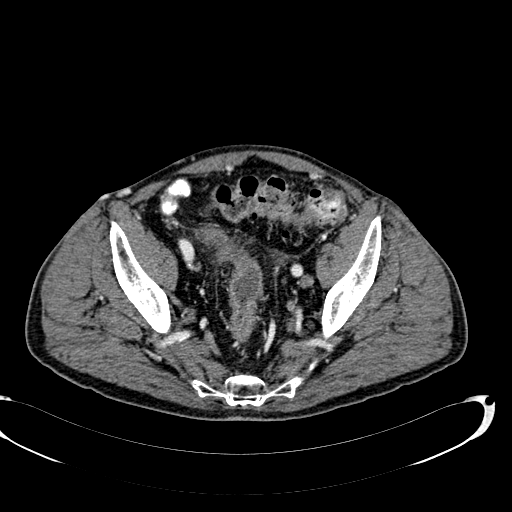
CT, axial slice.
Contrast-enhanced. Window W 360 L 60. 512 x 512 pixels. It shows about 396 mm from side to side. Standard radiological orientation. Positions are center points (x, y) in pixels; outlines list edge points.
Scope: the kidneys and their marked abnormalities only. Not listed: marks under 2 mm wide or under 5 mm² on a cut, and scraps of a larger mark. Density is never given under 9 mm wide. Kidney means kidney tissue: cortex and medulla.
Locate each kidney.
The slice lies below the level of the kidney, by about 11 cm; no kidney tissue is cut.
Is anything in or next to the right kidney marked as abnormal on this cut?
No.
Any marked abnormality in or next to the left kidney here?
No.